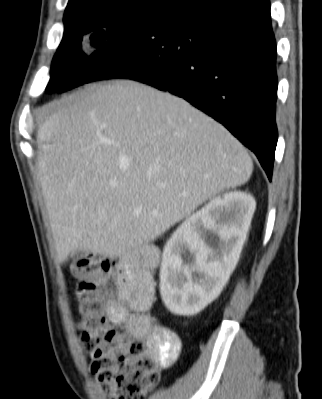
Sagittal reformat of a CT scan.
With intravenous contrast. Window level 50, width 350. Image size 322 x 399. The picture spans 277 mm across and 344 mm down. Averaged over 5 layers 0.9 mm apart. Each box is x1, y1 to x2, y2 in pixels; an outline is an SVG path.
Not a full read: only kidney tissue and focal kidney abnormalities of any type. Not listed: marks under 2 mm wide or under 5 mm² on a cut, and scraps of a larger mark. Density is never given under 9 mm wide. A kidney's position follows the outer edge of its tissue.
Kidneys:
Right kidney x1=158 y1=189 x2=257 y2=319.
Abnormality of the right kidney, at point (222, 198); marked on only a few slices.